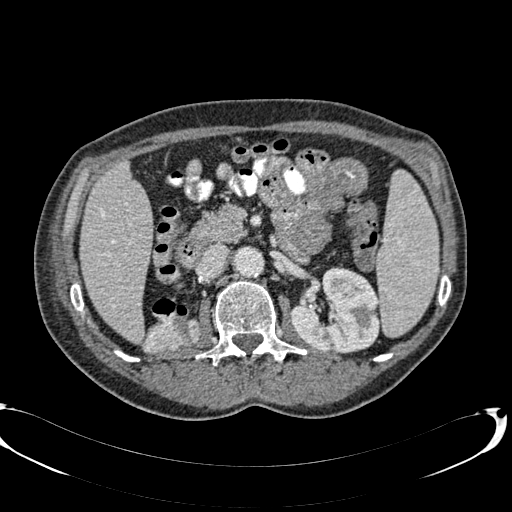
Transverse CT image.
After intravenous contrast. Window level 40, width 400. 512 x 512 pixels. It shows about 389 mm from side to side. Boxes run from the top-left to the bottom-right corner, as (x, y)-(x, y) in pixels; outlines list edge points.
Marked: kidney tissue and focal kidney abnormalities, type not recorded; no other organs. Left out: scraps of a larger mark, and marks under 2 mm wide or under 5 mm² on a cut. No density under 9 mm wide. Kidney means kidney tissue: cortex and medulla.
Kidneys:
The right renal fossa holds no kidney. Left kidney tissue: (290, 267)-(381, 355), at the level of its mid portion.